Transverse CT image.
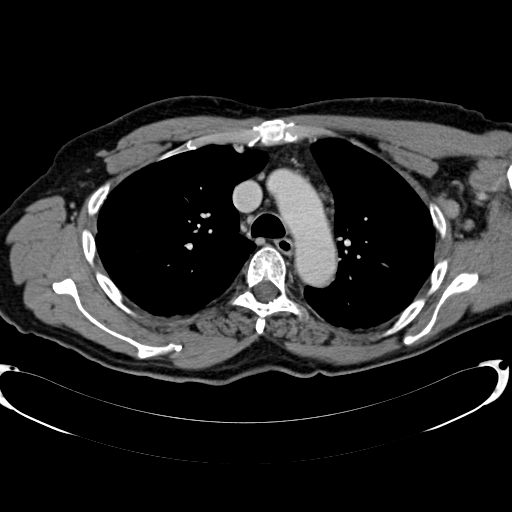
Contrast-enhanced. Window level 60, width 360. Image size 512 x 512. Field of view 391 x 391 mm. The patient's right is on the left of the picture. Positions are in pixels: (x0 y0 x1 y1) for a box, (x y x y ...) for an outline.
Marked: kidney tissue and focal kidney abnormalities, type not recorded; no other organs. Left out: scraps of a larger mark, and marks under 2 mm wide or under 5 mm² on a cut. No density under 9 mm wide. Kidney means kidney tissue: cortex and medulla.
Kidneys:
The slice lies above the level of the kidneys, by roughly 21 cm; no kidney tissue is cut.